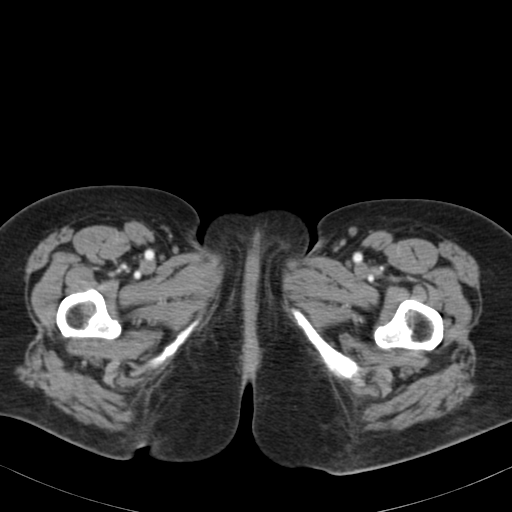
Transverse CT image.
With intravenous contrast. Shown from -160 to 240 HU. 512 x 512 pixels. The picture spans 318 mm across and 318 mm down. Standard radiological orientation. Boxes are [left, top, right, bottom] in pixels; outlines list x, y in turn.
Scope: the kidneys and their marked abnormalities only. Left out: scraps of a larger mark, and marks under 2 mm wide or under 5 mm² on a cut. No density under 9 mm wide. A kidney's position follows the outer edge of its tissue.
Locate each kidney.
No kidney is on this slice, which lies about 25 cm below the level of the kidneys.
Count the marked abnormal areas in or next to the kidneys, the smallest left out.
None.